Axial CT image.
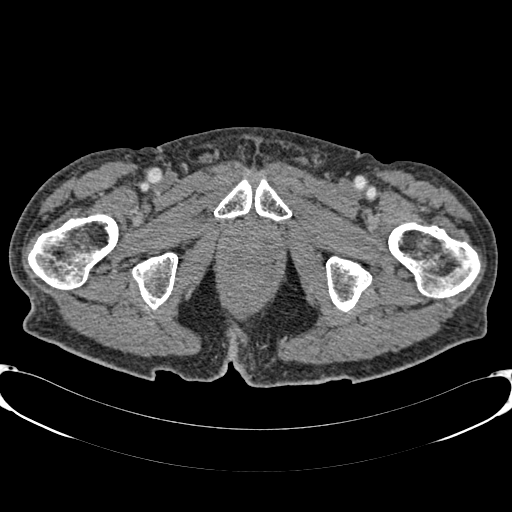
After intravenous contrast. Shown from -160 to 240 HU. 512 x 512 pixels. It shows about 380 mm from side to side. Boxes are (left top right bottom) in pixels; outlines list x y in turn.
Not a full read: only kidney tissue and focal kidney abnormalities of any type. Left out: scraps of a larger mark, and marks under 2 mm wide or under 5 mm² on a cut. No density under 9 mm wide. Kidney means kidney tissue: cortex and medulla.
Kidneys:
No kidney is on this slice, which lies about 23 cm below the level of the kidneys.